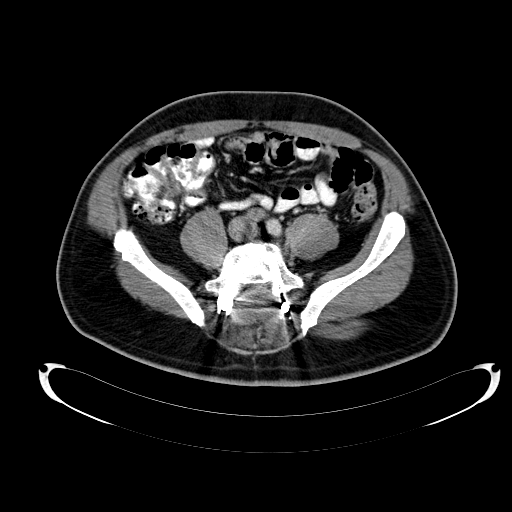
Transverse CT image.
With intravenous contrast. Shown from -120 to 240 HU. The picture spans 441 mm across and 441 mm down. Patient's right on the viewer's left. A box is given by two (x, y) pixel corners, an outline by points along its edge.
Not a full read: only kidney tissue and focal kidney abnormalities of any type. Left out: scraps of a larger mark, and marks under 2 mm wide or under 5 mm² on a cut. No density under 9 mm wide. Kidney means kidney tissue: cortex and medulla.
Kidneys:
This slice is roughly 5 cm below the level of the kidneys and shows no kidney.